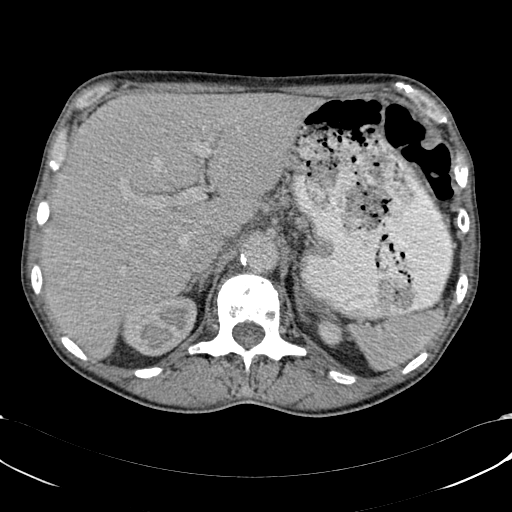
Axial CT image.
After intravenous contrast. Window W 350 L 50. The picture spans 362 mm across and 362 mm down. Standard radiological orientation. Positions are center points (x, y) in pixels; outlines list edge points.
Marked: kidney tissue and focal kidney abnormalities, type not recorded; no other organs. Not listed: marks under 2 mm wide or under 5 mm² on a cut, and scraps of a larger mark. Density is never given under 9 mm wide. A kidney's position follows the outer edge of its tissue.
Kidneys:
Right kidney tissue: outline (172, 298) (191, 298) (195, 303) (196, 322) (193, 330) (188, 337) (168, 352) (158, 356) (146, 356) (141, 352) (130, 347) (124, 341) (123, 337) (123, 320) (129, 311) (141, 305) (157, 304); the slice crosses its upper pole. Left kidney tissue: outline (326, 321) (336, 323) (341, 328) (343, 332) (341, 342) (337, 346) (328, 346) (325, 341) (319, 335) (319, 325) (322, 322), cut through its upper pole.
No focal abnormality is marked in either kidney on this image.